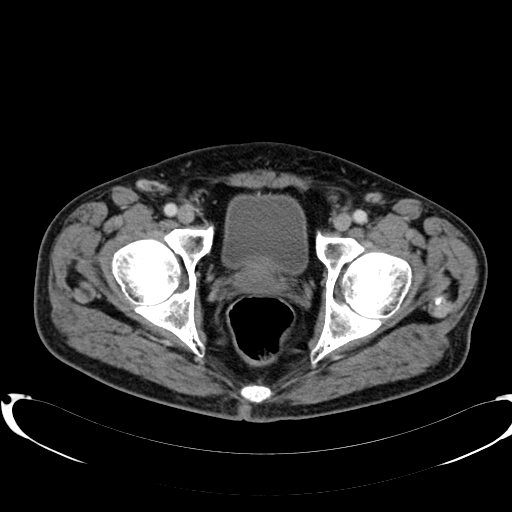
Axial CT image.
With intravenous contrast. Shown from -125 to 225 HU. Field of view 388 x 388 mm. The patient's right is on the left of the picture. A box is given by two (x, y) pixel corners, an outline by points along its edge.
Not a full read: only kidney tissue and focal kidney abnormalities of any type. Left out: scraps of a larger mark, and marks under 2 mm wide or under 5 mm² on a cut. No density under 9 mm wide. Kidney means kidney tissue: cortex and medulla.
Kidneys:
This slice is roughly 15 cm below the level of the kidneys and shows no kidney.